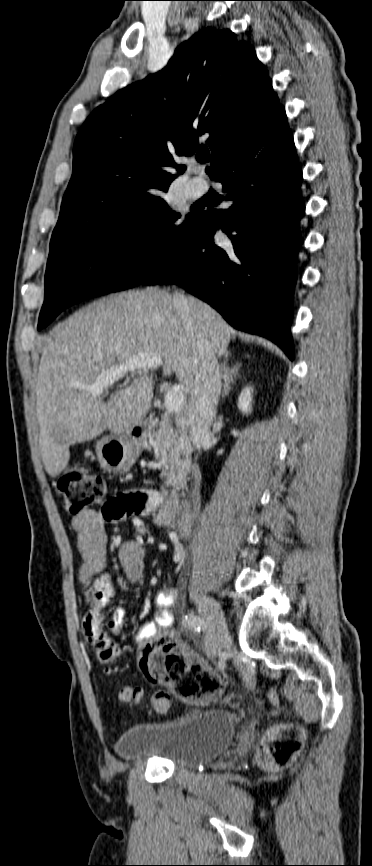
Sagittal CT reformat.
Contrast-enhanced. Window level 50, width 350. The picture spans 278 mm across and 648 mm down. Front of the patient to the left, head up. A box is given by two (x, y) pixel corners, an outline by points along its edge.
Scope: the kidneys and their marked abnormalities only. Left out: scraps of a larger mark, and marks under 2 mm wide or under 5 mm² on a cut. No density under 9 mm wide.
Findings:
Right kidney tissue: (236, 385)-(255, 415).
No abnormality is recorded in the right kidney on this cut.